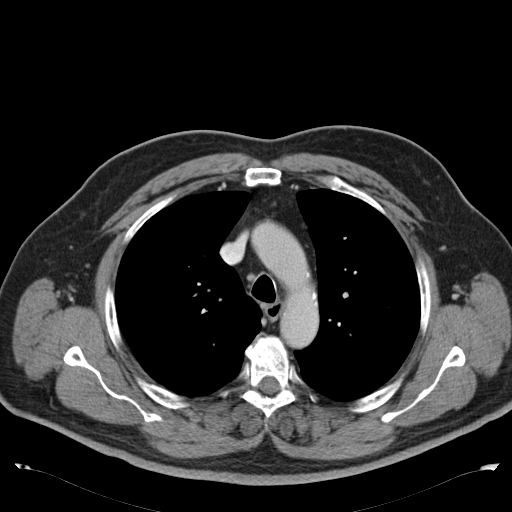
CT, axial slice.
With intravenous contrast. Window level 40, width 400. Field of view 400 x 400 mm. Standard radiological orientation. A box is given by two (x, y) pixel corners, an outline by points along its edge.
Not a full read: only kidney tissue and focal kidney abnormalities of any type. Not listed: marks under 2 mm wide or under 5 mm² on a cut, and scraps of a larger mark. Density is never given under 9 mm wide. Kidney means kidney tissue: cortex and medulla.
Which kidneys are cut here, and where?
No kidney is on this slice, which lies about 19 cm above the level of the kidneys.
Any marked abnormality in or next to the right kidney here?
No.
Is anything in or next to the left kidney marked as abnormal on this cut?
No.